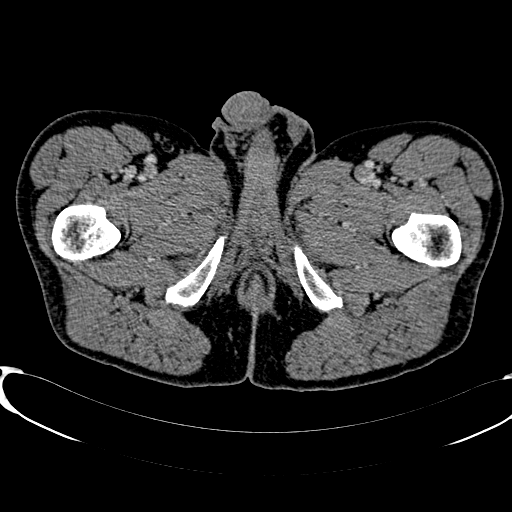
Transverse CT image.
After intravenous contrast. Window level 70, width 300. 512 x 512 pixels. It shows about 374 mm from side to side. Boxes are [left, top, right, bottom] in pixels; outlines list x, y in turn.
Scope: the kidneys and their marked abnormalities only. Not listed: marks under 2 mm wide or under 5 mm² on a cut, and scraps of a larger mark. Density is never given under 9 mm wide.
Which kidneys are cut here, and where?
This slice is roughly 25 cm below the level of the kidneys and shows no kidney.
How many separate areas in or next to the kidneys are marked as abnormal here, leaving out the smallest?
None.